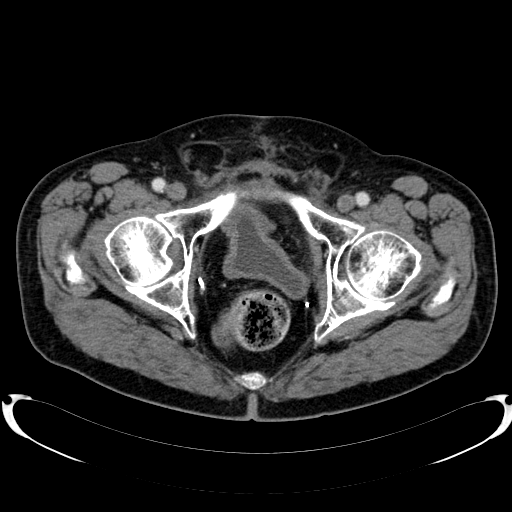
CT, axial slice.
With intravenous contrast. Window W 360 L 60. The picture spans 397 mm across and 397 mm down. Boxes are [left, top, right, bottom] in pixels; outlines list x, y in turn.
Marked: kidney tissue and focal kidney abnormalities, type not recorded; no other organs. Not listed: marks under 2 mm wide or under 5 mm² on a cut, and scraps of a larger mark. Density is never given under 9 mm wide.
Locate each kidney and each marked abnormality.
The slice lies below the level of the kidneys, by roughly 17 cm; no kidney tissue is cut.